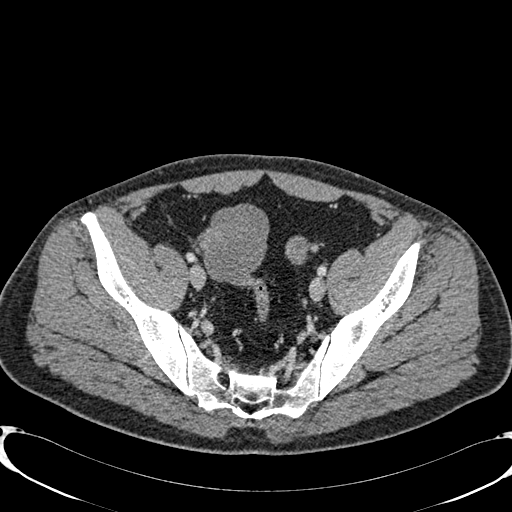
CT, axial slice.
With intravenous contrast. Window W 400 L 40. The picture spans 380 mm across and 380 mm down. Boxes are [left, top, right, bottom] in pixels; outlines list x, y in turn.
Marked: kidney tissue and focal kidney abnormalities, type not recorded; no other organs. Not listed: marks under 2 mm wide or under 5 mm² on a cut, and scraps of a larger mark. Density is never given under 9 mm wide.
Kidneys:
This slice is about 16 cm below the level of the kidneys and shows no kidney.